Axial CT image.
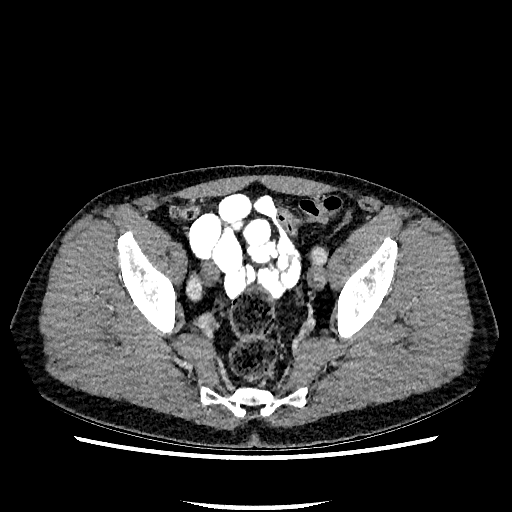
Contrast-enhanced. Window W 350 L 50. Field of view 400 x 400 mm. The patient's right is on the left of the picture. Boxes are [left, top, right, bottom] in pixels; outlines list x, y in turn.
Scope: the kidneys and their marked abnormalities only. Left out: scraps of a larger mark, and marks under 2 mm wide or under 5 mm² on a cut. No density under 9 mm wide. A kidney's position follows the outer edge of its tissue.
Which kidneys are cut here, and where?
The slice lies below the level of the kidneys, by about 15 cm; no kidney tissue is cut.
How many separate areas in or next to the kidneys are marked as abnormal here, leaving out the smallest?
None.